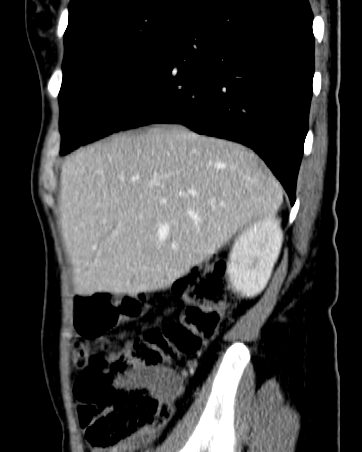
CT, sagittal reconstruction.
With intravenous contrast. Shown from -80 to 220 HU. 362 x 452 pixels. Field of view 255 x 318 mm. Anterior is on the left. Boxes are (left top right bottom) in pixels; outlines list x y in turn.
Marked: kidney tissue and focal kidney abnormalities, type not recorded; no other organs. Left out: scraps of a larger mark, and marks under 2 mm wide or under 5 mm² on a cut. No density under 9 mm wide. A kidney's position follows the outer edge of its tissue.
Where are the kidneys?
Right kidney (226 215 284 299).
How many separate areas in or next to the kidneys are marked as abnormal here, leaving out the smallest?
None.
The right kidney shows no marked focal lesion here.